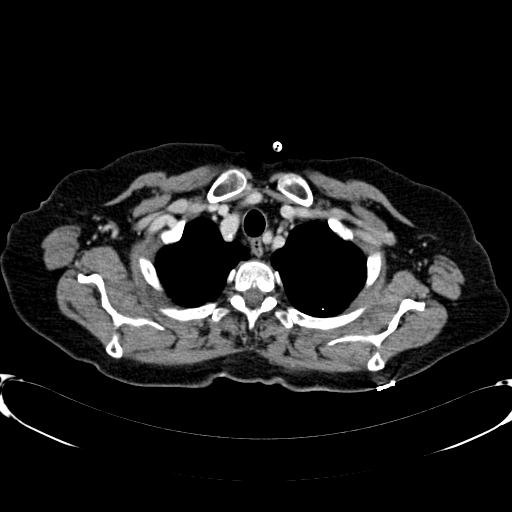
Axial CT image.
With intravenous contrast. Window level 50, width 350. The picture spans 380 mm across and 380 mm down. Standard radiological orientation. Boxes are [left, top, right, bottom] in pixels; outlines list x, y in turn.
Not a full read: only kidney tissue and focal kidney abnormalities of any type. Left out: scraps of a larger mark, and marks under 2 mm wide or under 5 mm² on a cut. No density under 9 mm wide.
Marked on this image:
The slice lies above the level of the kidney, by about 27 cm; no kidney tissue is cut.